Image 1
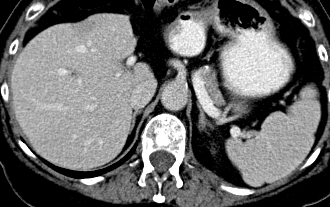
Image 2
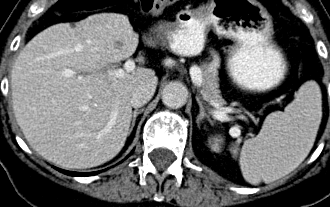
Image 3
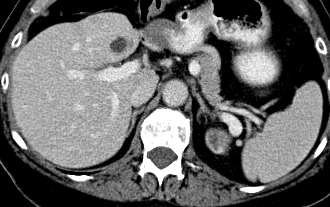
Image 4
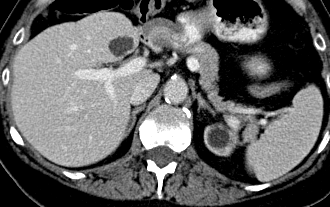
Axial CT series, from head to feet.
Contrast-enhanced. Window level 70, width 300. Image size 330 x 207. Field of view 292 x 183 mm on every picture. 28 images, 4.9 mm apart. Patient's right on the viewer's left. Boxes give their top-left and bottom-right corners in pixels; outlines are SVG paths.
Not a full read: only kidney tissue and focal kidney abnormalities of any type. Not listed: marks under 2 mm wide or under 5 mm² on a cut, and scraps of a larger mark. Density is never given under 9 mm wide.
The left kidney comes into view on image 2. No focal abnormality is marked on images 1 to 4.
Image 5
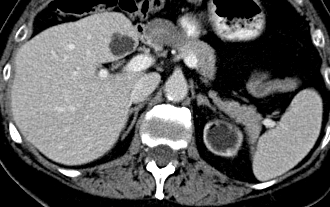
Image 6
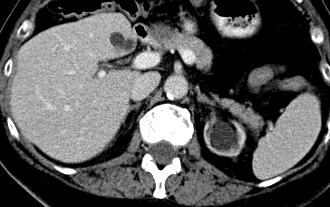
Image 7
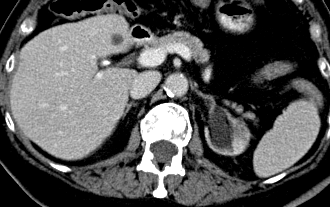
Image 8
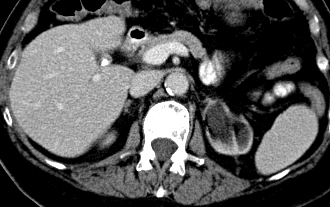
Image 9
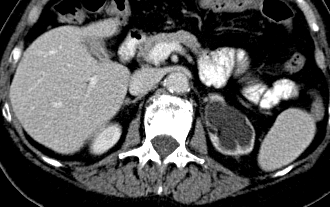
Right kidney: first seen on image 8. Image 9: right kidney x1=88 y1=122 x2=123 y2=156 and left kidney x1=206 y1=116 x2=257 y2=158. Images 5 to 9: no focal abnormality recorded.
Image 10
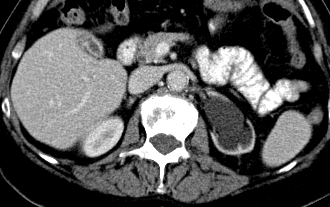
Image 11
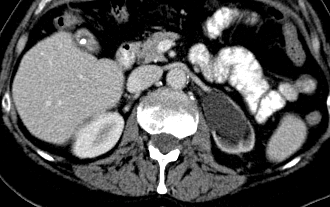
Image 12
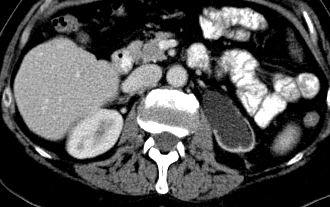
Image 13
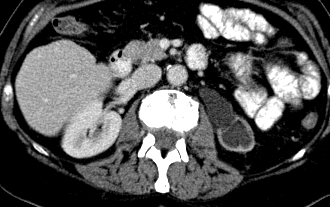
On image 11, right kidney x1=70 y1=111 x2=126 y2=160 and left kidney x1=210 y1=119 x2=258 y2=156. Images 10 to 13: no focal abnormality recorded.
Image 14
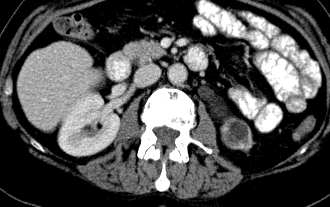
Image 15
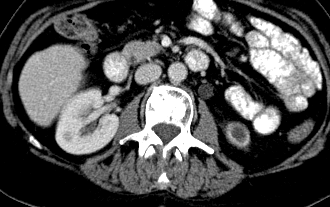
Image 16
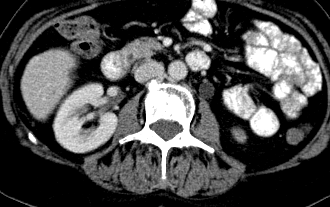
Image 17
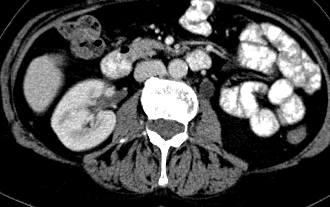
On image 14, right kidney x1=56 y1=91 x2=122 y2=158 and left kidney x1=219 y1=118 x2=254 y2=152. Images 14 to 17: no focal abnormality recorded. Left kidney: last seen on image 16.
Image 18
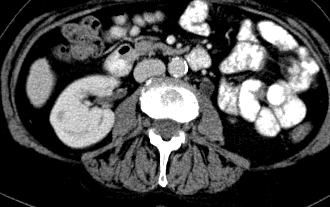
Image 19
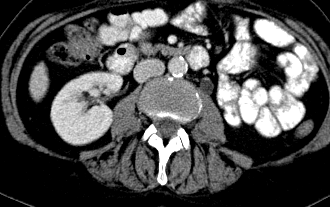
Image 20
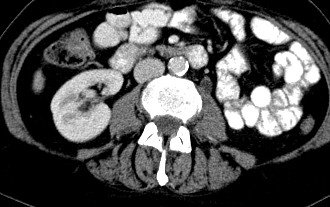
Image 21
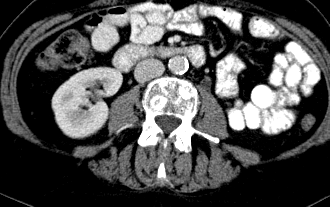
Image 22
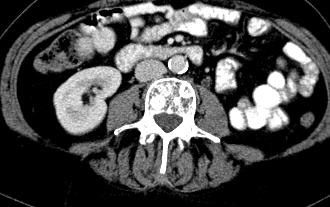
On image 21, right kidney x1=50 y1=65 x2=125 y2=139. No focal abnormality is marked on images 18 to 22.
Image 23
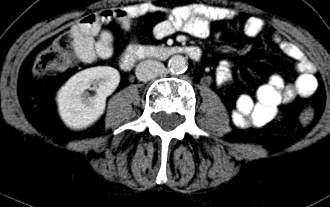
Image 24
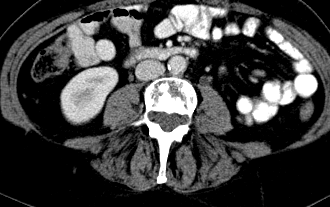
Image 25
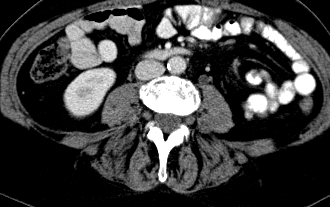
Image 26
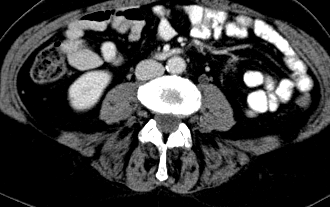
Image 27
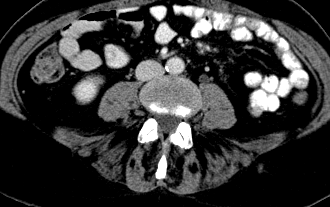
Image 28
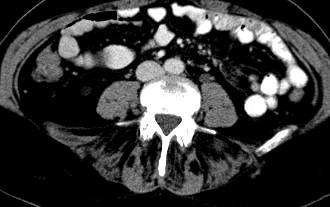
Image 23: right kidney x1=56 y1=64 x2=122 y2=130. No focal abnormality is marked on images 23 to 28. The right kidney ends on image 27.
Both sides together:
Right kidney: about 11.5 cm long, about 160 mL of kidney tissue, no marked focal abnormalities.
The left kidney measures about 7 cm from pole to pole (tissue volume about 20 mL), with no marked focal abnormalities.